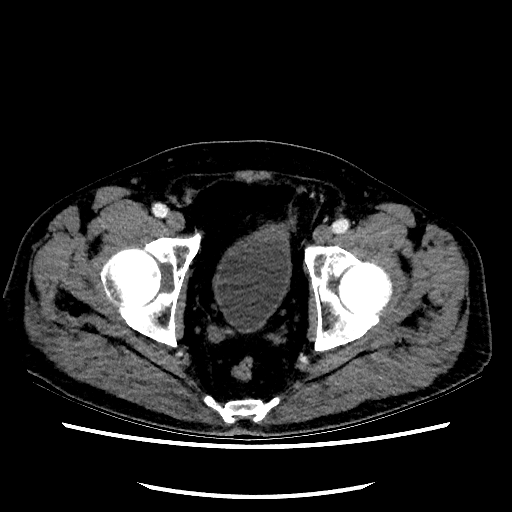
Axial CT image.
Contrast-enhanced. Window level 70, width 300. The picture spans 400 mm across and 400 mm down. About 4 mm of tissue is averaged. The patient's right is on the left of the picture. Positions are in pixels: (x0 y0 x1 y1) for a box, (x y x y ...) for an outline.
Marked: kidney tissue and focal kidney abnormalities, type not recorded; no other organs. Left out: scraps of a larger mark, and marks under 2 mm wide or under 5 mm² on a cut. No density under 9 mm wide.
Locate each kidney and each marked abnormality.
This slice is about 17 cm below the level of the kidneys and shows no kidney.